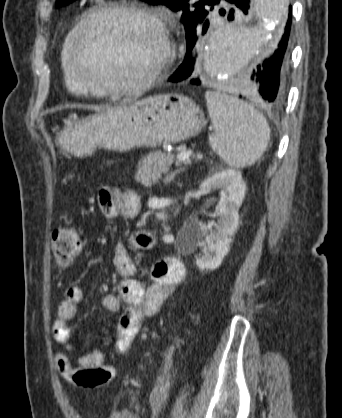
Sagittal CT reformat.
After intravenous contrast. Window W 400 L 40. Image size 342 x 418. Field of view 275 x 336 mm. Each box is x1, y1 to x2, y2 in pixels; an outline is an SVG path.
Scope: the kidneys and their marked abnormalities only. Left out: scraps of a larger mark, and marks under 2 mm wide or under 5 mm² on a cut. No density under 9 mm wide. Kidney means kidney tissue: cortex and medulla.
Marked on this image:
Left kidney x1=194 y1=168 x2=248 y2=272.
| Finding | Site and notes | Size | Density | Location |
|---|---|---|---|---|
| abnormality, left kidney | anterior part | 0.6 x 0.2 cm | - | x1=194 y1=253 x2=204 y2=258 |
| abnormality, left kidney | - | 0.7 x 0.5 cm | - | x1=207 y1=249 x2=217 y2=256 |
| abnormality, left kidney | under 5 mm on this cut | - | - | x1=212 y1=240 x2=218 y2=245 |